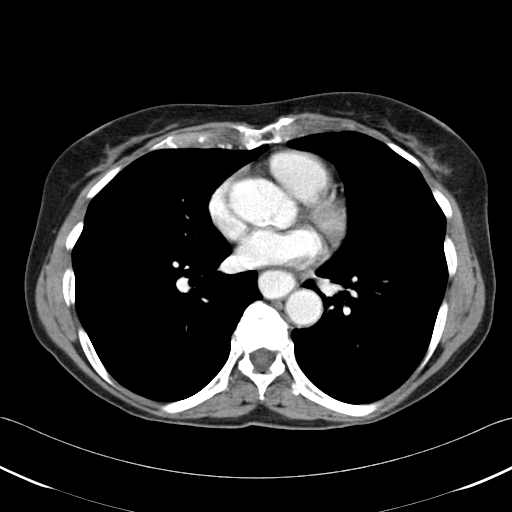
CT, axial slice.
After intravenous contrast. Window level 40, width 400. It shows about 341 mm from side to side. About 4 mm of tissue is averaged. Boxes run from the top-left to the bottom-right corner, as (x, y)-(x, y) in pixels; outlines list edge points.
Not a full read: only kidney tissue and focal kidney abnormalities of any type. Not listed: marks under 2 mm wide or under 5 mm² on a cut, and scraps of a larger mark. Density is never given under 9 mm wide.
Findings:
No kidney is on this slice, which lies about 8 cm above the level of the kidneys.